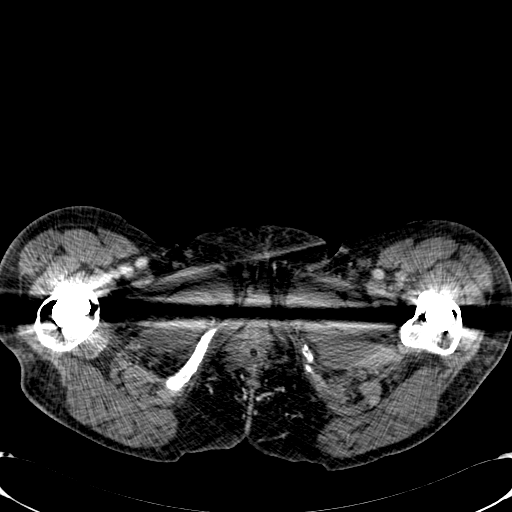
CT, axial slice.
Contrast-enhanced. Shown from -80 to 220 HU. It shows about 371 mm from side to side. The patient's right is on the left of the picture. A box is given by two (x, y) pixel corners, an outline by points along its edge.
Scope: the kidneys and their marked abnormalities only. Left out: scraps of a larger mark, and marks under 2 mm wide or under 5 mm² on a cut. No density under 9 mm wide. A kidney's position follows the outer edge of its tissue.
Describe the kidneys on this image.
This slice is roughly 21 cm below the level of the kidneys and shows no kidney.